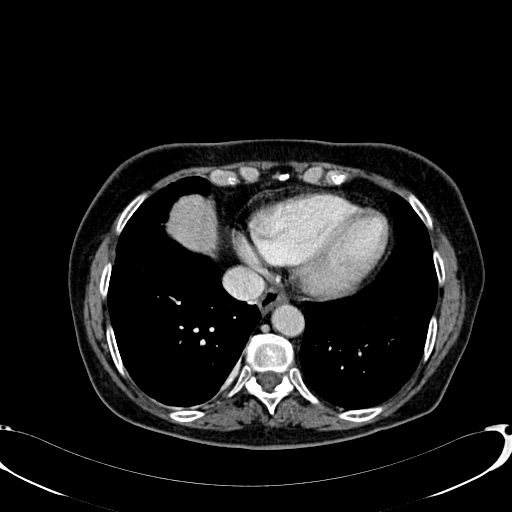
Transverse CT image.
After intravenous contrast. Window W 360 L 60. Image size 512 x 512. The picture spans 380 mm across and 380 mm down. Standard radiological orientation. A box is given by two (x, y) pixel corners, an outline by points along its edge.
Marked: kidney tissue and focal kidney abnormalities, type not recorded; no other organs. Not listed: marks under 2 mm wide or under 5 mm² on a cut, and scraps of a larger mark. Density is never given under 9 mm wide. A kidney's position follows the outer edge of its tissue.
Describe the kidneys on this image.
This slice is roughly 6 cm above the level of the kidneys and shows no kidney.